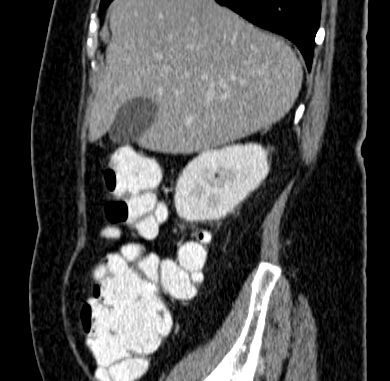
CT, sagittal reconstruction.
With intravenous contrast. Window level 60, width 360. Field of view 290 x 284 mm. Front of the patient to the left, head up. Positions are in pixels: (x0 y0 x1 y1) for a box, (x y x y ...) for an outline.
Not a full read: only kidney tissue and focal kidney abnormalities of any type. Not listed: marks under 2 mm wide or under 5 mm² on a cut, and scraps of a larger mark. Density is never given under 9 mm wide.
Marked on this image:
Right kidney tissue: (173 143 270 224).
The right kidney shows no marked lesion here.